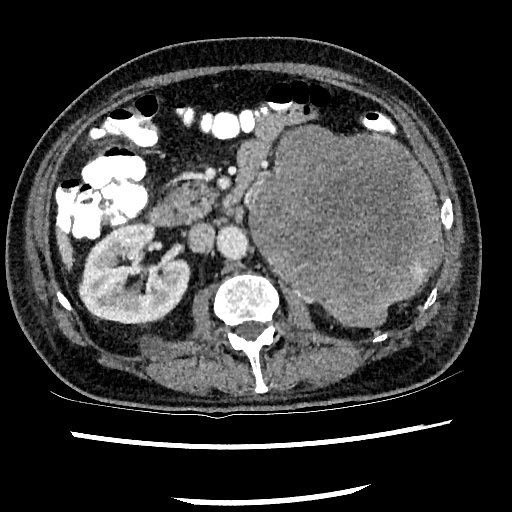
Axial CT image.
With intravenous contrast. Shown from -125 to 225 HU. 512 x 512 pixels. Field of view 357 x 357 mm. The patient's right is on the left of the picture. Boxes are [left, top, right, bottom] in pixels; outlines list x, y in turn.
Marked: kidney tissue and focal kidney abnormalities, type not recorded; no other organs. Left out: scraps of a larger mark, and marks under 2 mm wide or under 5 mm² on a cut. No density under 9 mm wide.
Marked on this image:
Right kidney tissue: [78, 223, 193, 325], cut through its mid portion. On the left, this cut meets only the focal abnormality; it joins the kidney tissue on other slices.
- Focal abnormality of the left kidney, 150 x 126 mm, outline [308, 125, 317, 125, 323, 127, 330, 131, 332, 134, 339, 136, 370, 135, 386, 136, 394, 139, 400, 143, 415, 160, 417, 165, 423, 172, 436, 198, 440, 211, 442, 236, 444, 242, 444, 254, 442, 255, 442, 263, 440, 264, 440, 262, 439, 262, 438, 268, 429, 280, 413, 296, 404, 301, 395, 302, 387, 309, 386, 319, 382, 326, 379, 328, 359, 328, 345, 325, 326, 308, 313, 302, 308, 297, 302, 296, 297, 293, 275, 272, 265, 257, 253, 232, 249, 214, 249, 200, 254, 190, 256, 182, 263, 172, 268, 172, 275, 165, 283, 137, 292, 130]; average density 50 HU.
The right kidney shows no marked focal abnormality here.